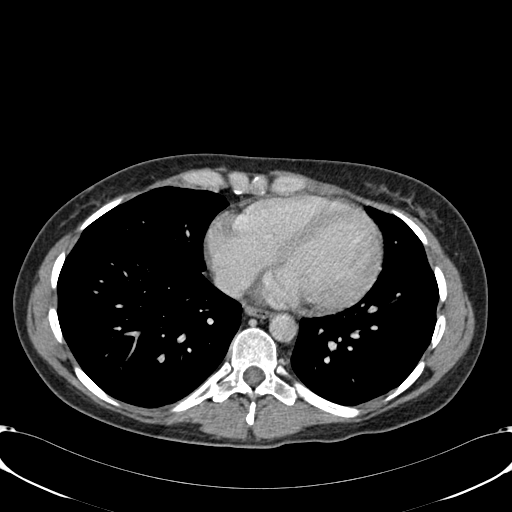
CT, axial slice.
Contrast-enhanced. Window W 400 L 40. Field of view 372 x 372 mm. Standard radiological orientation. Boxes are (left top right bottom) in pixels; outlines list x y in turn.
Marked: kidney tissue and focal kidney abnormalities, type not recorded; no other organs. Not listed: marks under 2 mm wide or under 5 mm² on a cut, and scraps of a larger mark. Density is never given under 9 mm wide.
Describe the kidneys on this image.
The slice lies above the level of the kidneys, by roughly 6 cm; no kidney tissue is cut.